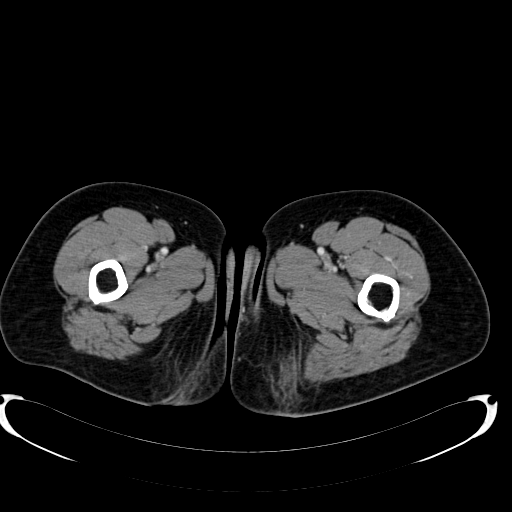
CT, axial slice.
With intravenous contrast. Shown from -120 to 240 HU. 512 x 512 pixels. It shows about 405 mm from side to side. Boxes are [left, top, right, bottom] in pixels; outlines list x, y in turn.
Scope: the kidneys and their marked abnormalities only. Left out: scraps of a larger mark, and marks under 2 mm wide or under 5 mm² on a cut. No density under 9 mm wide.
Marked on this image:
No kidney is on this slice, which lies roughly 26 cm below the level of the kidney.